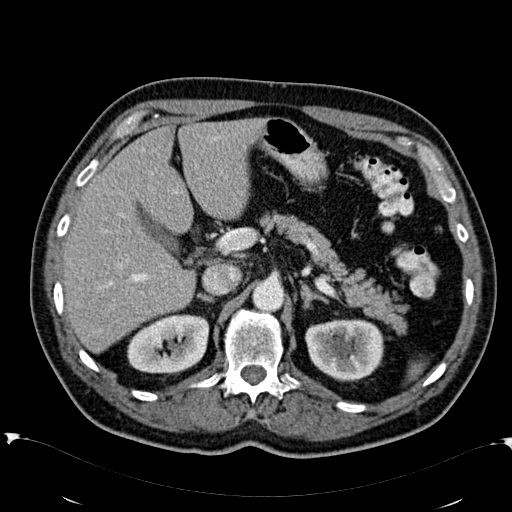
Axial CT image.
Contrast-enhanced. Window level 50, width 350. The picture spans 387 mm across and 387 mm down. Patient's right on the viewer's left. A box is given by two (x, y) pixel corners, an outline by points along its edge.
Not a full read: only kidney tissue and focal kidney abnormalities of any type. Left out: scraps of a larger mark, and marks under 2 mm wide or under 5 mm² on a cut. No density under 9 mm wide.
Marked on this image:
Right kidney (125, 313)-(211, 376), at the level of its upper pole. Left kidney (303, 318)-(385, 382), at the level of its upper pole.
No focal abnormality is marked in either kidney on this image.